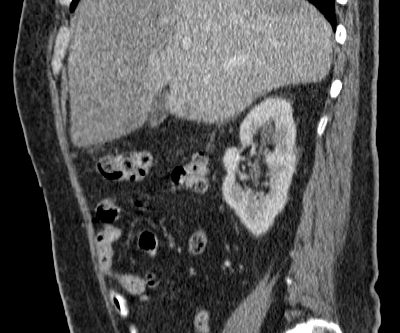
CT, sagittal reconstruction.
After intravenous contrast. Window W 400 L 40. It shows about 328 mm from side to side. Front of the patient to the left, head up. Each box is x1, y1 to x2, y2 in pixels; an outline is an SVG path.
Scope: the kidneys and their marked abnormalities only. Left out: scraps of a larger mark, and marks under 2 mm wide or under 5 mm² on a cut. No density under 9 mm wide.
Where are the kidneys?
The right renal parenchyma is at x1=221 y1=93 x2=299 y2=238.
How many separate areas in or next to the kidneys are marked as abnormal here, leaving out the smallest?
None to list on this cut.